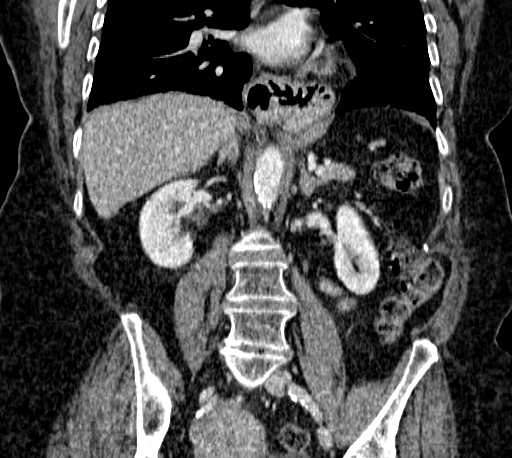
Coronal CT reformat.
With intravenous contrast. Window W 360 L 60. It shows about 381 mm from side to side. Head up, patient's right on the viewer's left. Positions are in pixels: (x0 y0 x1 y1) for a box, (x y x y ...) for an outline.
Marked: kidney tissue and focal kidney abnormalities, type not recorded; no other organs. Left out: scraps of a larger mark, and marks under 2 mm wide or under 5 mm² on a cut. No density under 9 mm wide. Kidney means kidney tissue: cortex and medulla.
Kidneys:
The right renal parenchyma is at (137 177 198 268). The left renal parenchyma is at (333 202 382 296).
No focal abnormality is marked in either kidney on this image.